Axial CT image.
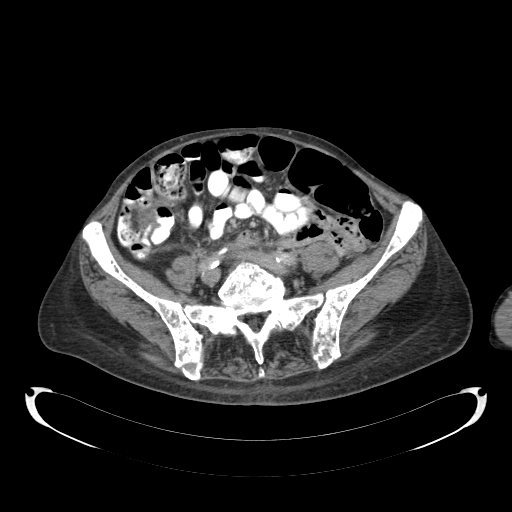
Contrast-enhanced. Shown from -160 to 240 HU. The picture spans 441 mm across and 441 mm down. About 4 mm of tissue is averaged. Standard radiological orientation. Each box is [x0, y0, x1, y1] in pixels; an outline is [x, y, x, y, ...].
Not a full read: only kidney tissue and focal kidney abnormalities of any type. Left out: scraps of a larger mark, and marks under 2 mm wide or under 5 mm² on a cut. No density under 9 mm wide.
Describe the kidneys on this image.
No kidney is on this slice, which lies less than 3 cm below the level of the kidneys.